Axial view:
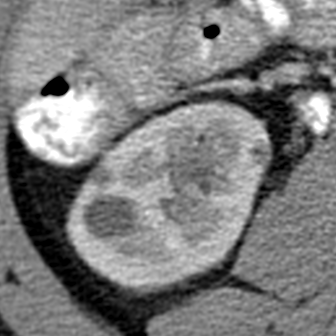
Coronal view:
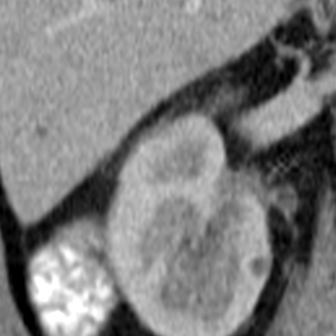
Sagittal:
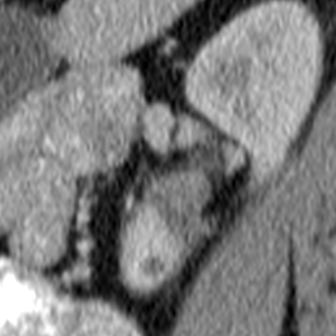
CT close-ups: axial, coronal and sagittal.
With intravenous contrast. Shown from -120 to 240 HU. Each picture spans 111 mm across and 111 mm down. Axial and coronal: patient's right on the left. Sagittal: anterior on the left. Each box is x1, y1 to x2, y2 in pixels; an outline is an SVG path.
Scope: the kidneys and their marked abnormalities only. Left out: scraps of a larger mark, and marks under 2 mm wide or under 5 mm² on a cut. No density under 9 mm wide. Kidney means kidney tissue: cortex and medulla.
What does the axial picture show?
Right kidney tissue: outline M193 103H231L236 108H244L251 113L257 121H262L268 132L269 143L267 145L259 142L252 150V155L259 162L265 163V170L263 172V179L258 182L255 190V195L250 206V213L244 224L240 226L239 235L229 247V252L213 264L210 269L197 272L189 277H184L179 282H171L168 287H148L145 290H136L133 287H123L120 282L96 271L94 266L84 259L83 255L78 250L75 239L70 236V209L78 200L81 186L86 182L89 176L94 173L107 150L115 147L123 139H126L128 134H131L136 129L158 118H162L165 113H170L178 108H185Z; the slice crosses its lower pole.
- 1.7 x 1.5 cm lesion of the right kidney, lateral part, at x1=84 y1=194 x2=137 y2=240; average density 20 HU, hypodense to the adjacent parenchyma (115 HU).
- 0.7 x 0.6 cm lesion of the right kidney, medial part, at x1=250 y1=140 x2=272 y2=164.
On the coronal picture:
Right kidney tissue: outline M191 114H199L210 118L217 128L219 138L224 147L227 171L219 180L227 189L215 197L217 200L221 203H233L245 196L242 195L243 190L251 191L258 184H263L265 187L268 247L270 256L256 259L253 264V269L249 273L255 276L266 273L267 278L247 320L230 335H157L153 334L142 325L133 309L129 306L113 273L107 265L106 252L109 218L112 201L117 188V178L126 155L134 149L148 131L164 122Z.
1.6 x 1.1 cm lesion of the right kidney, medial part, at x1=213 y1=169 x2=262 y2=206.
The right kidney has a lesion of 1.0 x 0.6 cm, medial lower pole, at x1=246 y1=255 x2=277 y2=278.
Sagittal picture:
Right kidney tissue: in two parts, outline M176 171H200L204 174L206 194L197 228L186 252L185 259L181 263L179 269L168 279L164 280L158 288L151 289L146 293H137L127 286L124 278L121 255L125 247L126 237L148 185L151 182H159L160 186L154 191L158 194L175 193L177 192L165 186L164 181L171 178L169 173Z and outline M259 0H298L308 8L318 24L321 39V59L318 66V83L304 125L298 131L294 143L286 156L278 163L275 170L271 173H267L261 181H257L254 177L252 163L240 155L235 143L219 135L189 106L186 99V72L202 45L213 36L217 35L233 18L245 9L252 7Z.
- 0.8 x 0.7 cm lesion of the right kidney, lower pole, at x1=140 y1=255 x2=165 y2=278.
- Lesion of the right kidney, at x1=151 y1=173 x2=181 y2=196; seen only at its margin on this cut.
Axial x1=250 y1=140 x2=272 y2=164, coronal x1=246 y1=255 x2=277 y2=278 and sagittal x1=140 y1=255 x2=165 y2=278 show the same lesion: right kidney, medial lower pole, 9 x 7 x 6 mm (transverse x AP x craniocaudal).